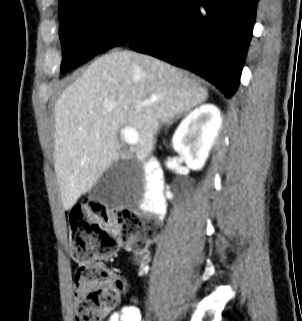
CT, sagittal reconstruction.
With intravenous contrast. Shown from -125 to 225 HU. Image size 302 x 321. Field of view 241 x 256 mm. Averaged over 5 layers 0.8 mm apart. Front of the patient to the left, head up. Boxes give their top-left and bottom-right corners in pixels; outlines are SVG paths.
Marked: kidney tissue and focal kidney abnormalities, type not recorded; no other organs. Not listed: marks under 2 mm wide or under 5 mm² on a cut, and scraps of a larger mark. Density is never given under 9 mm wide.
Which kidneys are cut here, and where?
Right kidney tissue: x1=171 y1=102 x2=225 y2=172.
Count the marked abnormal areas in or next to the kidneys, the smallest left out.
None.
No focal abnormality is recorded in the right kidney on this cut.